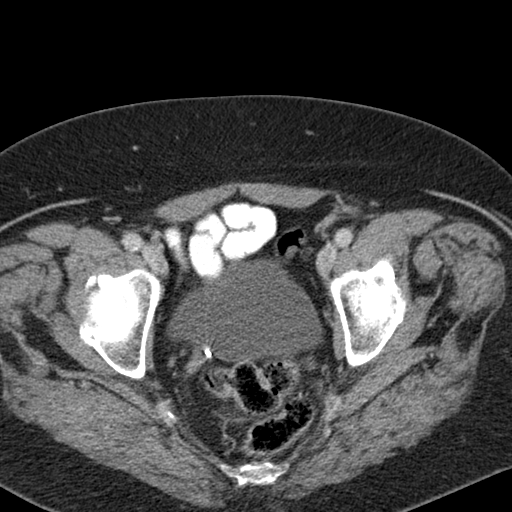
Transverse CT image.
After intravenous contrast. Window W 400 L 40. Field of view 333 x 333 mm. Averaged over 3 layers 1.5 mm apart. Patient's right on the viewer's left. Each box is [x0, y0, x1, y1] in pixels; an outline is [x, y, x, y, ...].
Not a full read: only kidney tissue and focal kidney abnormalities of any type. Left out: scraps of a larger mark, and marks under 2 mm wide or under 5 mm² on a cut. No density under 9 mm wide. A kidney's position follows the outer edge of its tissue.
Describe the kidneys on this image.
The slice lies below the level of the kidneys, by roughly 14 cm; no kidney tissue is cut.